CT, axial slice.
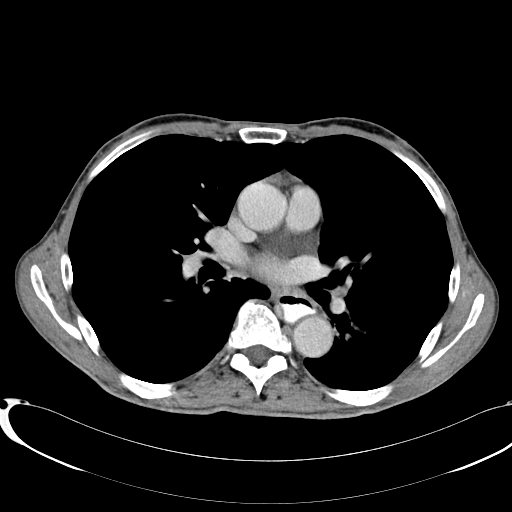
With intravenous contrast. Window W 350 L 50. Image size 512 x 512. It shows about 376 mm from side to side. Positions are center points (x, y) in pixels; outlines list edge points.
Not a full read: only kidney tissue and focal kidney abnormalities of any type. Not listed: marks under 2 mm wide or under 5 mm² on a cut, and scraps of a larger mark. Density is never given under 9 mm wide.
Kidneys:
The slice lies above the level of the kidneys, by about 12 cm; no kidney tissue is cut.